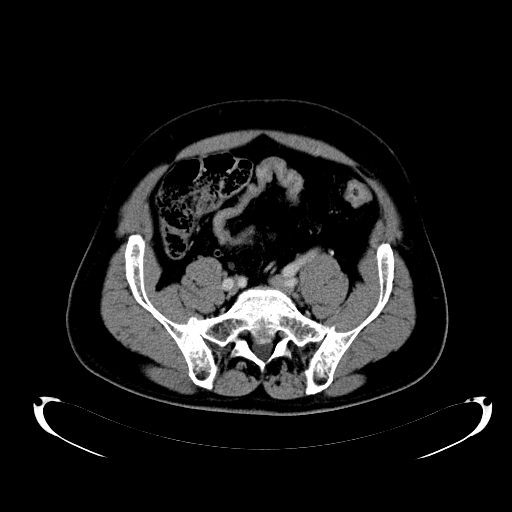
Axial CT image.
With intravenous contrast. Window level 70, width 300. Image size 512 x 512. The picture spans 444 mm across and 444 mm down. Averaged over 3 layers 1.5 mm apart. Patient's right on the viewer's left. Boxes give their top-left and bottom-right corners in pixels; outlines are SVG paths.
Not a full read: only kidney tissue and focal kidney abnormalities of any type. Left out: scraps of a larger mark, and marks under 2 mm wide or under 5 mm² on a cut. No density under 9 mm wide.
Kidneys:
No kidney is on this slice, which lies roughly 6 cm below the level of the kidneys.